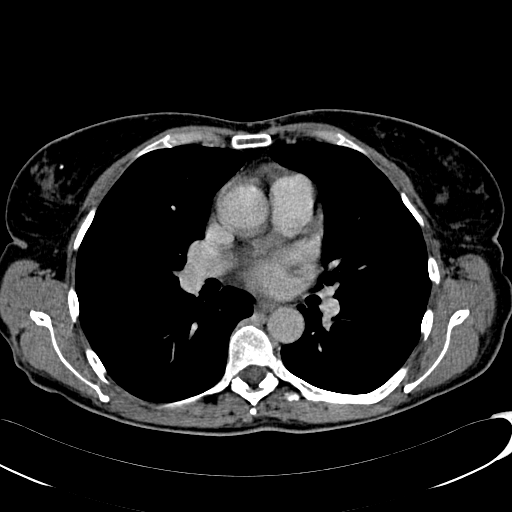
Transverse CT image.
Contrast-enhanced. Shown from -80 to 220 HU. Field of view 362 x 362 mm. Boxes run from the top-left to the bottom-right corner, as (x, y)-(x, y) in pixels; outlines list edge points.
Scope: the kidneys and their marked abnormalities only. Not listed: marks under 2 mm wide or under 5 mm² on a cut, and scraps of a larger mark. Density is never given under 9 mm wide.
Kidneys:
This slice is roughly 11 cm above the level of the kidneys and shows no kidney.